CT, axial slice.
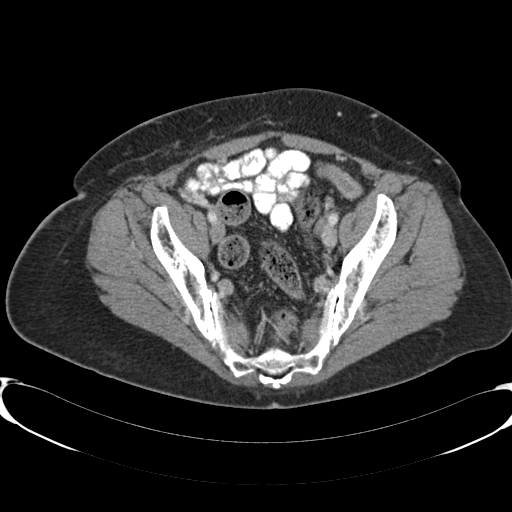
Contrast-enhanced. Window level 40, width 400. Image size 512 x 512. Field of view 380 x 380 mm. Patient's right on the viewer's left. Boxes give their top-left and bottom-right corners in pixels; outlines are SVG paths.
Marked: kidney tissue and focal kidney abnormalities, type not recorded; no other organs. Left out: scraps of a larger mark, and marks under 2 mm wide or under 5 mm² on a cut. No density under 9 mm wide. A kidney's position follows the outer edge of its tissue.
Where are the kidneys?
The slice lies below the level of the kidneys, by about 11 cm; no kidney tissue is cut.
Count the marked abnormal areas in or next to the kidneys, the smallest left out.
None.